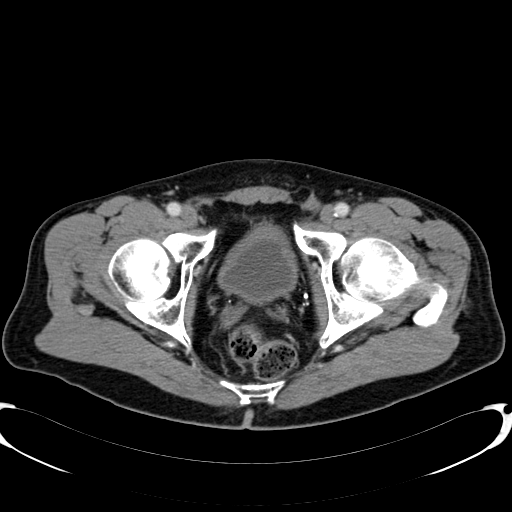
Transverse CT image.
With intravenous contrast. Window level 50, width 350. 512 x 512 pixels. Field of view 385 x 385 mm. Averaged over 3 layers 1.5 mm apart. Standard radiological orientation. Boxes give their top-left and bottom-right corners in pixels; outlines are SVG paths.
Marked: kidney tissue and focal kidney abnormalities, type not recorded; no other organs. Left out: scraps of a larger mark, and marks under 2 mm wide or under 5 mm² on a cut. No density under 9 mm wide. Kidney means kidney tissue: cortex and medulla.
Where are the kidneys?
No kidney is on this slice, which lies about 16 cm below the level of the kidneys.
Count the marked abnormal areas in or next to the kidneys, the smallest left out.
None.